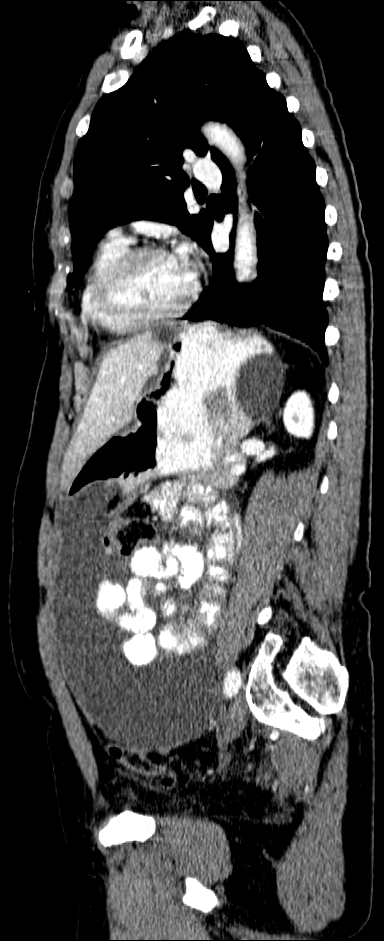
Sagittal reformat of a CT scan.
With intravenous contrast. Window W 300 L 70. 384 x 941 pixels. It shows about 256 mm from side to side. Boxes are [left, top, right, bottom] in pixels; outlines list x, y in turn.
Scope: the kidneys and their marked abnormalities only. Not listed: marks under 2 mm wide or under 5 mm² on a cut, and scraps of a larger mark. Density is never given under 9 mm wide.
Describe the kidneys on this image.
Left kidney tissue: [282, 392, 315, 438].
No focal lesion is recorded in the left kidney on this cut.